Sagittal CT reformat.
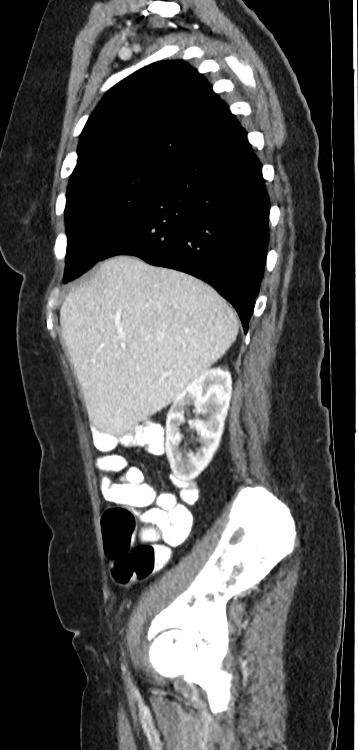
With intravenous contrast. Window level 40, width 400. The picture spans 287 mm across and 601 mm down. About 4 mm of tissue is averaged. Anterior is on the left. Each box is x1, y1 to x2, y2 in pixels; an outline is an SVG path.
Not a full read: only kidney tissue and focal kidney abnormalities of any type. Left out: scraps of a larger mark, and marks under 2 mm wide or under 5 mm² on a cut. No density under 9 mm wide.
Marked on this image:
Right kidney tissue: outline M215 368H220L225 372L229 371L232 379L231 400L227 416L225 418L223 434L219 447L208 465L192 482H182L173 474L165 451L166 417L171 406L179 396L200 375Z.
8 x 6 mm abnormality of the right kidney, upper pole, at x1=219 y1=363 x2=230 y2=373.